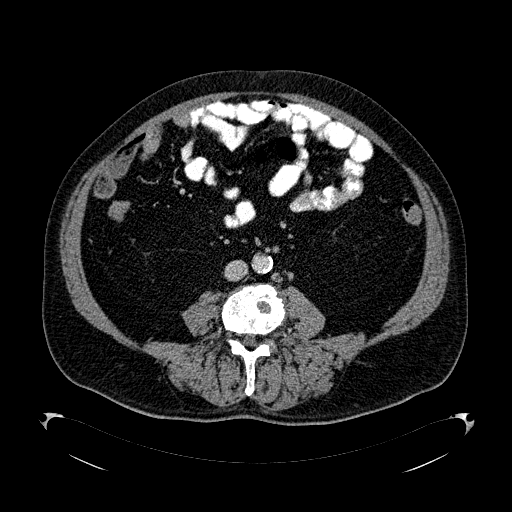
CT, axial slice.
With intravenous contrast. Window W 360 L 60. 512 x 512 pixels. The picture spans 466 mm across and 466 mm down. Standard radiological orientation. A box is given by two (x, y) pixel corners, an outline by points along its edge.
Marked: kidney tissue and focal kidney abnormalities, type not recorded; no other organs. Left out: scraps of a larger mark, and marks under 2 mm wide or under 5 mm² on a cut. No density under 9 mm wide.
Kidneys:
No kidney is on this slice, which lies about 3 cm below the level of the kidneys.